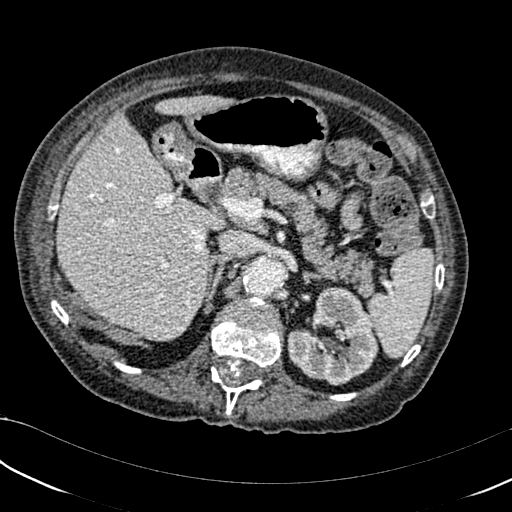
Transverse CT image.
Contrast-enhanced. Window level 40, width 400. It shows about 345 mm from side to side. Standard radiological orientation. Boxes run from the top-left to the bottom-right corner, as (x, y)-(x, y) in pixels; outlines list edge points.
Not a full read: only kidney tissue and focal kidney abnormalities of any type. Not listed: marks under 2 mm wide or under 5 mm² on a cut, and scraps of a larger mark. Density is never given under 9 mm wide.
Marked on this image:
There is no right kidney. Left kidney tissue: outline (325, 289) (344, 289) (345, 291) (350, 292) (361, 303) (362, 309) (364, 310) (365, 315) (367, 316) (368, 323) (370, 324) (372, 337) (374, 338) (375, 343) (377, 344) (377, 353) (375, 354) (374, 361) (372, 362) (371, 367) (364, 374) (359, 375) (358, 377) (354, 377) (352, 380) (348, 381) (347, 383) (344, 383) (343, 385) (330, 385) (331, 384) (328, 381) (322, 380) (321, 378) (310, 377) (305, 372) (302, 371) (297, 365) (295, 365) (289, 358) (289, 332) (300, 328) (309, 329) (310, 333) (313, 335) (316, 343) (318, 344) (316, 349) (319, 352) (325, 350) (336, 361) (339, 361) (341, 358) (344, 357) (344, 353) (346, 352) (347, 347) (350, 345) (350, 342) (344, 338) (343, 326) (331, 326) (323, 319) (315, 315) (316, 300) (318, 299) (319, 294) (323, 292).
No abnormality is recorded in the left kidney on this cut.